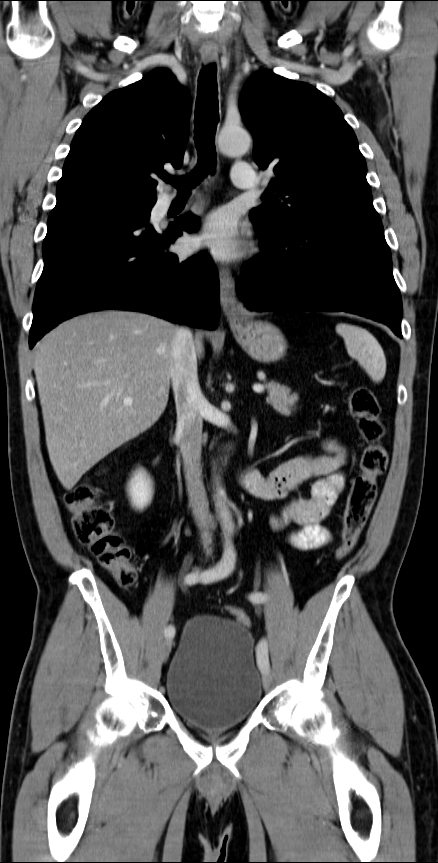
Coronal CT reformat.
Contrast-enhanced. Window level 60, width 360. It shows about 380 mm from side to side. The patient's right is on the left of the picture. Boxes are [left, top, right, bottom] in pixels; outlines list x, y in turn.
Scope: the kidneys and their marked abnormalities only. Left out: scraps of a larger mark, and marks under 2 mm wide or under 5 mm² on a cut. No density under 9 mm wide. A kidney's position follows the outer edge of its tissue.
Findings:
Right kidney tissue: [124, 465, 155, 511]. The left kidney is not seen on this cut.
No focal lesion is recorded in the right kidney on this cut.